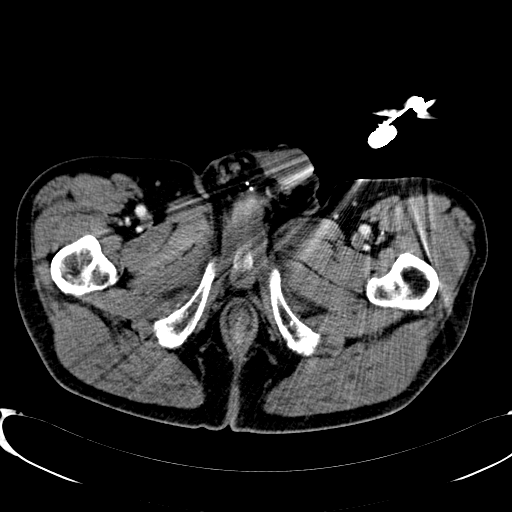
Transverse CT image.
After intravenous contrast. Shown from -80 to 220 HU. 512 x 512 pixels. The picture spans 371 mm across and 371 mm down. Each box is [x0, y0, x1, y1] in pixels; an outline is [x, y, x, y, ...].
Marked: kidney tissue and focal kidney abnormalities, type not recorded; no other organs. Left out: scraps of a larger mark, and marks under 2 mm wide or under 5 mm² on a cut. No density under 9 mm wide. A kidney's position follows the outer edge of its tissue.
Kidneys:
The slice lies below the level of the kidneys, by roughly 24 cm; no kidney tissue is cut.